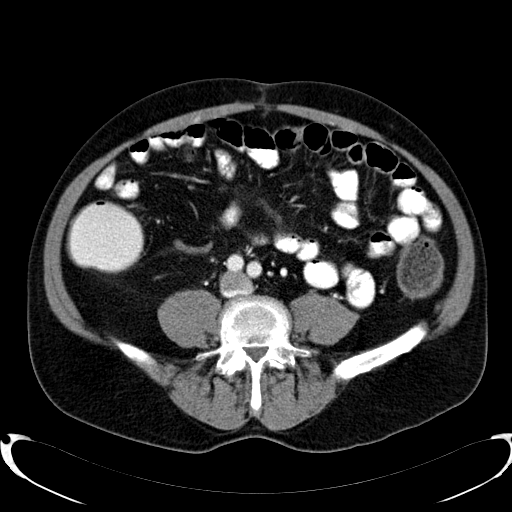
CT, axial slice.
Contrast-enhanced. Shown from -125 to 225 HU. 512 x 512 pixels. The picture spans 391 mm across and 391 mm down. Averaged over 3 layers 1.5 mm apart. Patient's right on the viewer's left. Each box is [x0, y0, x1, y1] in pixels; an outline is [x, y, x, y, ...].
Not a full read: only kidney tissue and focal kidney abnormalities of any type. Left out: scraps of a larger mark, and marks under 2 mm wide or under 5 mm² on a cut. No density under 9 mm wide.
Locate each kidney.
This slice is less than 3 cm below the level of the kidney and shows no kidney.
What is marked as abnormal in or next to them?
None.